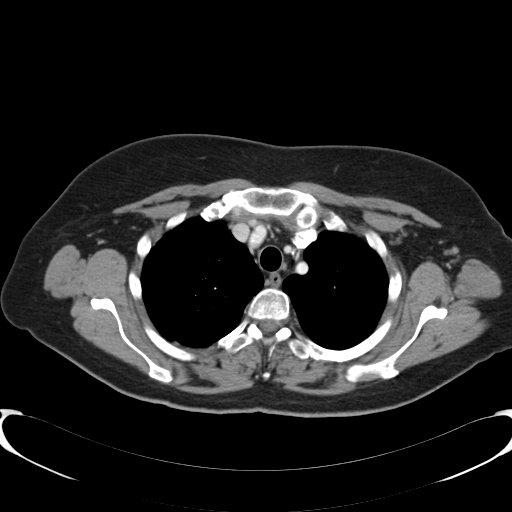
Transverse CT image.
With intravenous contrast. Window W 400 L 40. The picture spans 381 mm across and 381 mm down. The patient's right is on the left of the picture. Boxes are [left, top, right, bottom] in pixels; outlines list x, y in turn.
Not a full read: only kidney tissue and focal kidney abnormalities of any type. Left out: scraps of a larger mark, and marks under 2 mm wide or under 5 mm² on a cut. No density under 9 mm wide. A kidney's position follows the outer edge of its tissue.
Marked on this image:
No kidney is on this slice, which lies about 24 cm above the level of the kidneys.